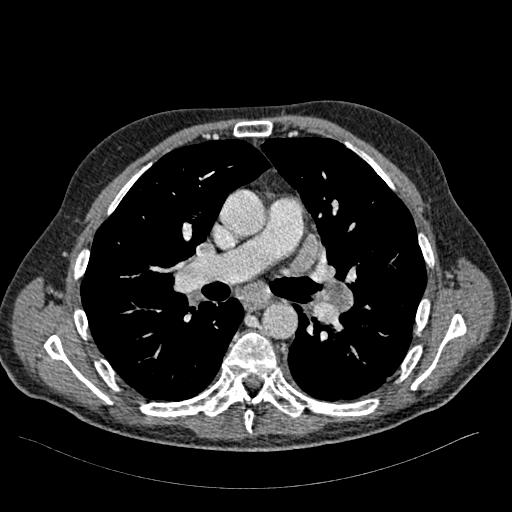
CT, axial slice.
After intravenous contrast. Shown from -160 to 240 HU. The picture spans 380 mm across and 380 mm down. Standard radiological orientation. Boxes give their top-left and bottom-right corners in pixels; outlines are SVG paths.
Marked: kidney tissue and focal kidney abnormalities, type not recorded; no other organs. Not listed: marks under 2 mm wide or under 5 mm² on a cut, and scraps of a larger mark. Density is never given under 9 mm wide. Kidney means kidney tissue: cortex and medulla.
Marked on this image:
No kidney is on this slice, which lies about 15 cm above the level of the kidneys.